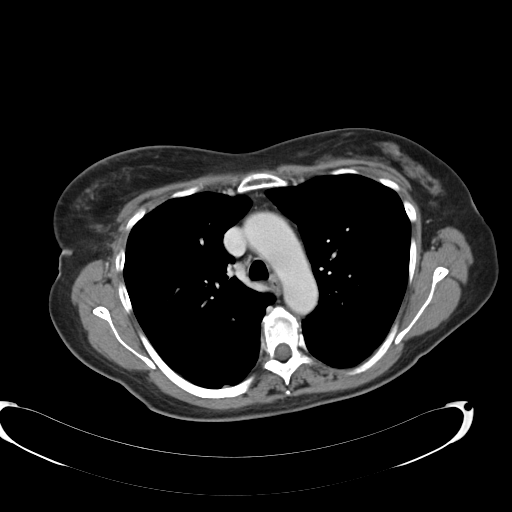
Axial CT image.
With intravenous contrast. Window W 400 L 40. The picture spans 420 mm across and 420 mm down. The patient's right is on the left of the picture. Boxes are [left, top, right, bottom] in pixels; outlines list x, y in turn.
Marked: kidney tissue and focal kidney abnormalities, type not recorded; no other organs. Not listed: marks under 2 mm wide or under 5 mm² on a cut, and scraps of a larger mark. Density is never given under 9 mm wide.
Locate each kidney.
This slice is roughly 17 cm above the level of the kidneys and shows no kidney.
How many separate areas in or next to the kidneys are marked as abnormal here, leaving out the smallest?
None.